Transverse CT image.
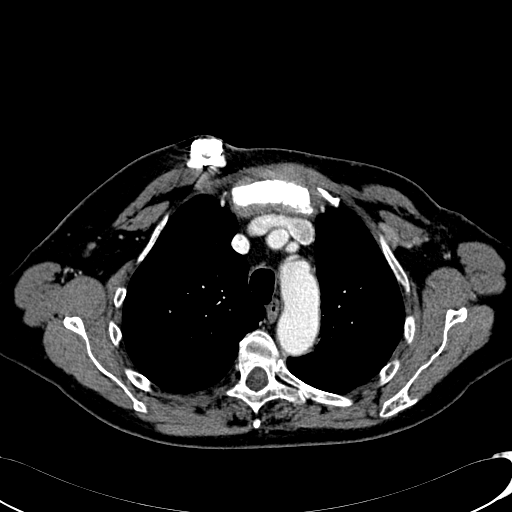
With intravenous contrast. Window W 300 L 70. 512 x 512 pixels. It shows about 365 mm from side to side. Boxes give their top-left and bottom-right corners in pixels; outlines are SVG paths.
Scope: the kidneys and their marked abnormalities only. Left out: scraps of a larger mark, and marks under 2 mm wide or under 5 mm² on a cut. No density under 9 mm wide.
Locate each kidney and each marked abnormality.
No kidney is on this slice, which lies about 18 cm above the level of the kidneys.